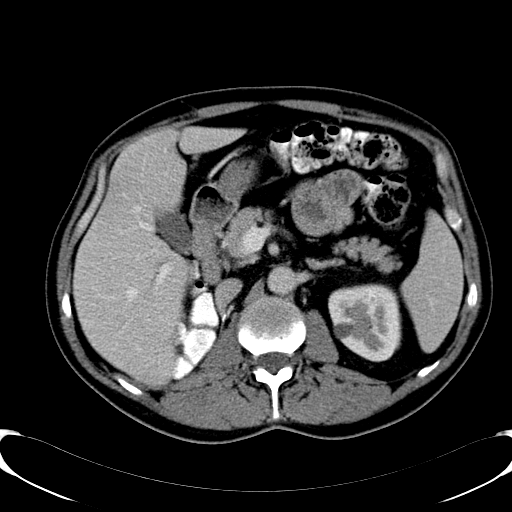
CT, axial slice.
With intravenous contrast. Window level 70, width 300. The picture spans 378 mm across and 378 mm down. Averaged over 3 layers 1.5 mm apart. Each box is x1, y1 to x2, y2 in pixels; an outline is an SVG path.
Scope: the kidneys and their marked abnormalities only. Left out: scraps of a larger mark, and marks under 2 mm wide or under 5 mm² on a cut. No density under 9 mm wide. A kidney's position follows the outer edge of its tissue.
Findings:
No right kidney on this image. Left kidney tissue: outline M369 286H380L390 290L393 293L396 300L399 315L400 332L398 336L397 347L390 355V358L382 362H374L365 359L349 349L341 341V338L343 337L352 335L355 332V327L351 323H343L333 326V320L328 306L329 298L333 293L334 295L336 292L342 290L354 287Z, cut through its upper pole.
16 mm abnormality of the left kidney, medial part, at x1=332 y1=322 x2=356 y2=340; about 30 HU inside, hypodense to the adjacent parenchyma (95 HU).